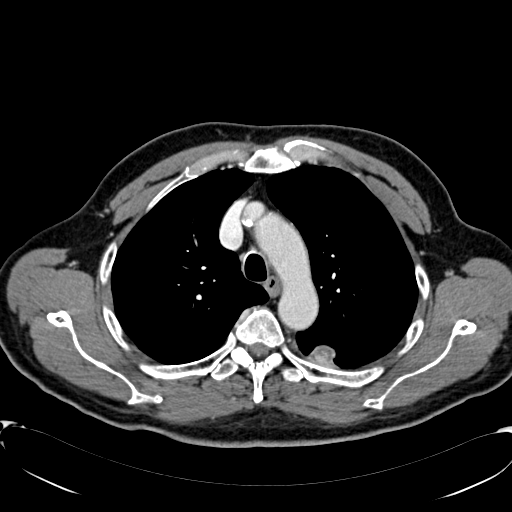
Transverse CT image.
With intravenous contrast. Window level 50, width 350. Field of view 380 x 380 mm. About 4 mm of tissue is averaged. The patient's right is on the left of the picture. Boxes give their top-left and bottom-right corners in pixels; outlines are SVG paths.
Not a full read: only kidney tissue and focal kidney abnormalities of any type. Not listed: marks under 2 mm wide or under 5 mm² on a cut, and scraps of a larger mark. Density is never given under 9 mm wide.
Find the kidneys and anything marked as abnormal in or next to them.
The slice lies above the level of the kidney, by about 20 cm; no kidney tissue is cut.